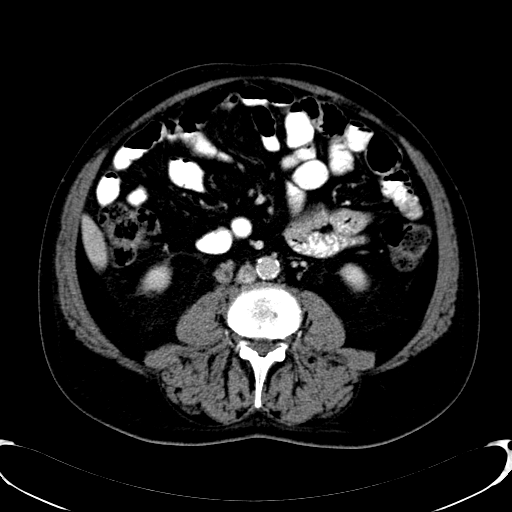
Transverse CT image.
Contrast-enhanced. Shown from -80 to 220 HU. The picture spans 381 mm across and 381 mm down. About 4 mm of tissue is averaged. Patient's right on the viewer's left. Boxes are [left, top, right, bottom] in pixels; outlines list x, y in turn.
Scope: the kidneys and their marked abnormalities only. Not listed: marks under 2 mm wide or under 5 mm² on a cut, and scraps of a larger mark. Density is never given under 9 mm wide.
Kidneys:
Right kidney tissue: outline [164, 265, 168, 266, 169, 269, 171, 270, 171, 282, 169, 283, 167, 288, 162, 290, 161, 292, 145, 292, 142, 289, 142, 281, 144, 280, 145, 275, 153, 267], cut through its lower pole. Left kidney tissue: outline [347, 265, 355, 265, 360, 267, 363, 270, 363, 272, 366, 274, 367, 277, 366, 289, 355, 290, 347, 284, 347, 282, 344, 280, 343, 276, 341, 275, 341, 270, 343, 269, 343, 267], at the level of its lower pole.
No focal lesion is recorded in either kidney on this cut.